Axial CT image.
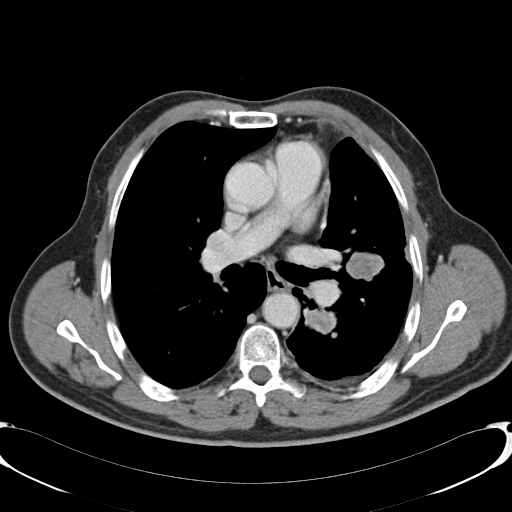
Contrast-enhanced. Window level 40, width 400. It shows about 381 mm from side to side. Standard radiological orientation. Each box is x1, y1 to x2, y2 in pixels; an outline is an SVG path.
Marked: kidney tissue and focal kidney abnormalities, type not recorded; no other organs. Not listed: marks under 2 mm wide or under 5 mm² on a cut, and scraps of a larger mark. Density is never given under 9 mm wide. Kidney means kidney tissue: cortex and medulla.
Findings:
This slice is roughly 16 cm above the level of the kidneys and shows no kidney.